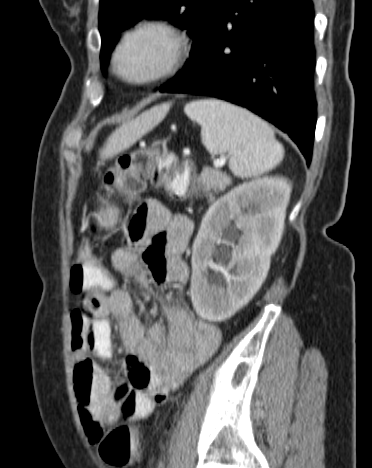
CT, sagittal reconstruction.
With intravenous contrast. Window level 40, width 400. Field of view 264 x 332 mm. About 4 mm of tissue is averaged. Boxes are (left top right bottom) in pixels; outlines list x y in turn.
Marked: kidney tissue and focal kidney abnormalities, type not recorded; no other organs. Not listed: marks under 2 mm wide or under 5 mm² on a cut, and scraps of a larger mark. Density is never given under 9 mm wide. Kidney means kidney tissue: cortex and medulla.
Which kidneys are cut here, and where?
Left kidney tissue: (188 174 293 326).
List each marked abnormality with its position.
None to list on this cut.